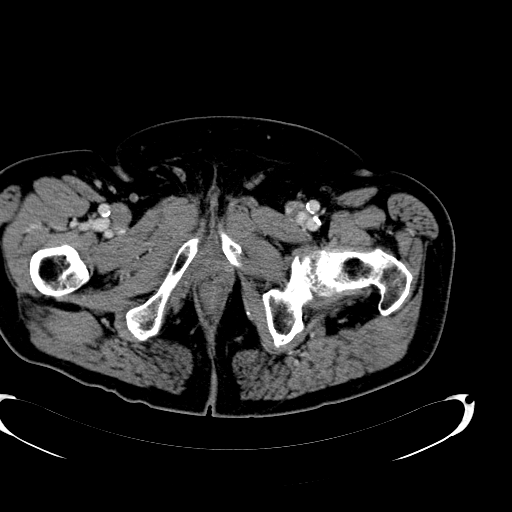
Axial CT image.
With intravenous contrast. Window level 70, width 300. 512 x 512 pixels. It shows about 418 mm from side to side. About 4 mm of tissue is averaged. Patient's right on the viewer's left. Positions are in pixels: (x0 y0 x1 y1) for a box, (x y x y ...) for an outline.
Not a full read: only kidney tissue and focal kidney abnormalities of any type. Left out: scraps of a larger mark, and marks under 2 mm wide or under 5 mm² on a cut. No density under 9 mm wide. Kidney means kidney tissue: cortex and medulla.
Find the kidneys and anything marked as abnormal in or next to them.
No kidney is on this slice, which lies roughly 19 cm below the level of the kidneys.